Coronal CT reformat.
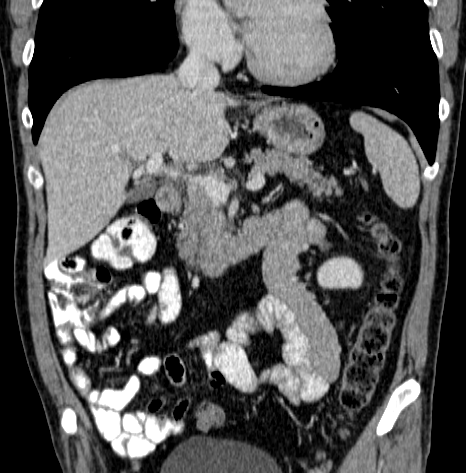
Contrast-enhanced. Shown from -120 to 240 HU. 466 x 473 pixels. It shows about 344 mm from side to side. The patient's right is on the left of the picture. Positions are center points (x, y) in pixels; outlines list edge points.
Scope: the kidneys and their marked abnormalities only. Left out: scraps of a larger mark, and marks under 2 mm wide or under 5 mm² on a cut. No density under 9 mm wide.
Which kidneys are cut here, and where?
No right kidney on this image. Left kidney tissue: outline (333, 258) (350, 258) (358, 264) (358, 267) (362, 272) (362, 280) (361, 284) (357, 288) (326, 289) (319, 284) (319, 270) (326, 262).
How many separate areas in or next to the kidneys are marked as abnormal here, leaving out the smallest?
None.
No lesion is recorded in the left kidney on this cut.